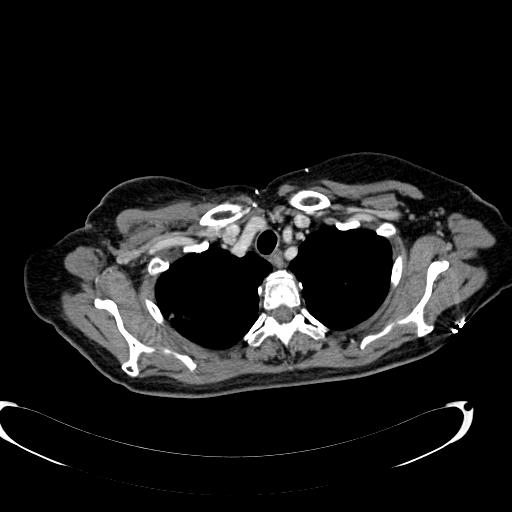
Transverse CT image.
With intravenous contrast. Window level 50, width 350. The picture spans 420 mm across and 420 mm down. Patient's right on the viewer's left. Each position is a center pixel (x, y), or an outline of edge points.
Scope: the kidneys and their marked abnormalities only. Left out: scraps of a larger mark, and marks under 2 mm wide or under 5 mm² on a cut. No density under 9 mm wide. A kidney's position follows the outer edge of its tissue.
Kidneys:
The slice lies above the level of the kidneys, by about 22 cm; no kidney tissue is cut.